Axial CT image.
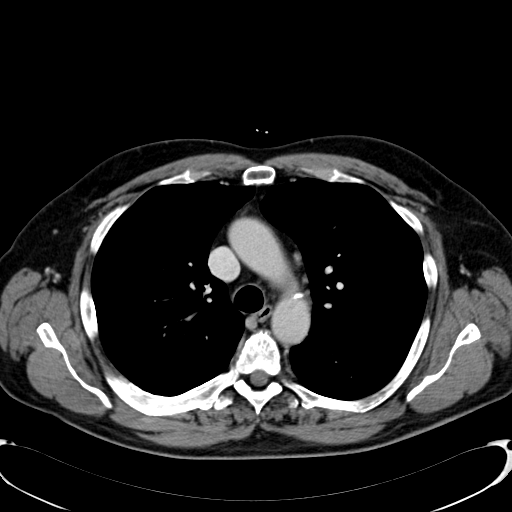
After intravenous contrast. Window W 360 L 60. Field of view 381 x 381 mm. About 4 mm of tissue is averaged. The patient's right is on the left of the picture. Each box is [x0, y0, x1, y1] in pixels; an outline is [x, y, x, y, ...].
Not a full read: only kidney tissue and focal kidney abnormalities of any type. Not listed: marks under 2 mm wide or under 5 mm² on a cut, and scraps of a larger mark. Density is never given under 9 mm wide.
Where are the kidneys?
The slice lies above the level of the kidneys, by roughly 20 cm; no kidney tissue is cut.
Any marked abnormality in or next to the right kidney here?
No.
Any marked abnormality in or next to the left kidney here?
No.